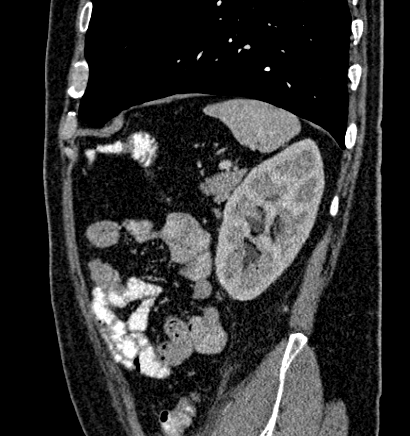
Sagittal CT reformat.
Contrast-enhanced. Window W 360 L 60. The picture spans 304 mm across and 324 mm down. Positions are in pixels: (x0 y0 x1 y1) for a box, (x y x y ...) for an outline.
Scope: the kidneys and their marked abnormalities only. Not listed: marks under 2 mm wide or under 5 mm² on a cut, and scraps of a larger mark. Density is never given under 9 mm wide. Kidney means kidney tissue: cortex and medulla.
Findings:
Left kidney (213 137 327 303).
The left kidney shows no marked abnormality here.